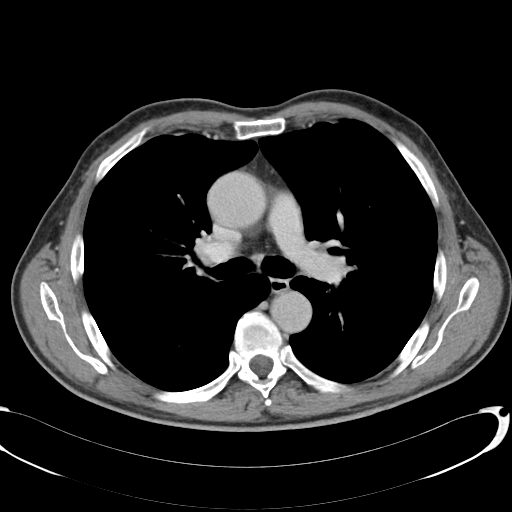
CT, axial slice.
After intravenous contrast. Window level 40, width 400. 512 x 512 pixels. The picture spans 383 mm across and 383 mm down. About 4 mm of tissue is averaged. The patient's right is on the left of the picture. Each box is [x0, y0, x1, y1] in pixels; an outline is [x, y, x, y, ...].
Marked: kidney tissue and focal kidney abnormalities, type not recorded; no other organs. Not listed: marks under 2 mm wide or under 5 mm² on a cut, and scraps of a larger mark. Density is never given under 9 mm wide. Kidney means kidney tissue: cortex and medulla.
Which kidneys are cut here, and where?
No kidney is on this slice, which lies about 18 cm above the level of the kidneys.
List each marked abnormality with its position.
None.